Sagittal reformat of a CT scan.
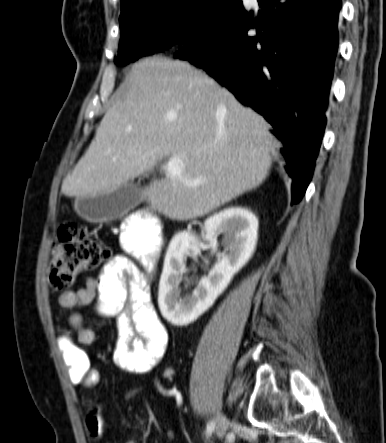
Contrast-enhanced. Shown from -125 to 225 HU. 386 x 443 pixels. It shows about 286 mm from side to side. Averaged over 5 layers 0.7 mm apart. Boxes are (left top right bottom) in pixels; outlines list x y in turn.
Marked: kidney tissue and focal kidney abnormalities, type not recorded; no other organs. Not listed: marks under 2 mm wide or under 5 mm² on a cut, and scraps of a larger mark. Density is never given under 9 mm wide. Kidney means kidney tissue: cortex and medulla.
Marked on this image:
Right kidney tissue: (156 202 261 328).